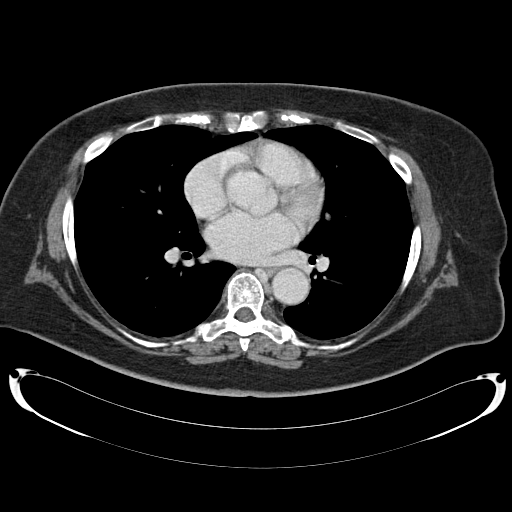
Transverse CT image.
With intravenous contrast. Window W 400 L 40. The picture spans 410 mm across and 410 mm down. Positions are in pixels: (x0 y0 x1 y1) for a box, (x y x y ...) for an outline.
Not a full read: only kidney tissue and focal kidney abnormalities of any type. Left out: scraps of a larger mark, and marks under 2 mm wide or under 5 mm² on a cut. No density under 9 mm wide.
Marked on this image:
This slice is about 17 cm above the level of the kidney and shows no kidney.